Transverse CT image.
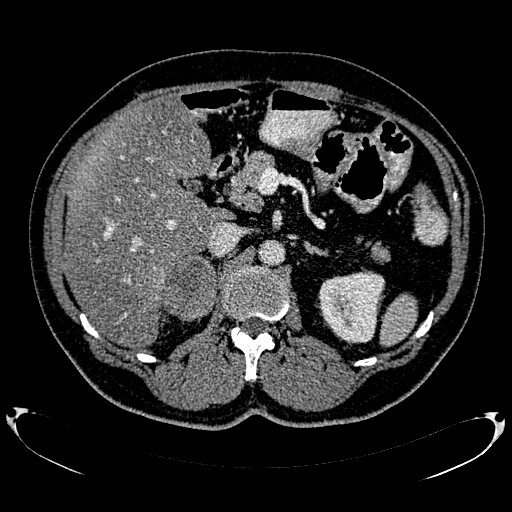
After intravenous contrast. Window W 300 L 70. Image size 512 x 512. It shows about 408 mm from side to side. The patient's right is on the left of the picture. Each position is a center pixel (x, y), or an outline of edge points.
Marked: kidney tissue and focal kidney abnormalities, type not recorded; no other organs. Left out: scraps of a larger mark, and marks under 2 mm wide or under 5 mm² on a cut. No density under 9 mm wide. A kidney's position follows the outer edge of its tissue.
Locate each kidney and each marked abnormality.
No right kidney on this image. Left kidney tissue: outline (360, 272) (373, 272) (374, 274) (383, 276) (385, 283) (384, 289) (379, 296) (378, 315) (376, 316) (376, 325) (373, 338) (365, 343) (350, 343) (349, 341) (341, 339) (339, 336) (336, 335) (335, 332) (331, 329) (328, 322) (324, 319) (323, 313) (321, 312) (320, 289) (325, 281) (334, 279) (335, 277) (359, 274), cut through its upper pole.
No abnormality is recorded in the left kidney on this cut.